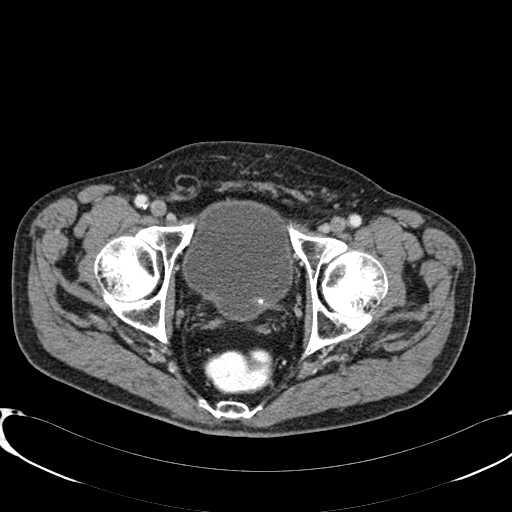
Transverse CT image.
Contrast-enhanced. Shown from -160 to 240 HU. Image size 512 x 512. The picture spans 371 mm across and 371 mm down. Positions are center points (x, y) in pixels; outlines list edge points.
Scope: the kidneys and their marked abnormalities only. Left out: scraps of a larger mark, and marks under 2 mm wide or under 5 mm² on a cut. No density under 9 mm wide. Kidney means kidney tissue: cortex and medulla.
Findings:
This slice is roughly 18 cm below the level of the kidneys and shows no kidney.